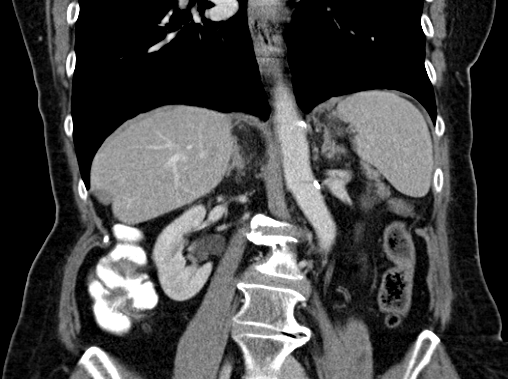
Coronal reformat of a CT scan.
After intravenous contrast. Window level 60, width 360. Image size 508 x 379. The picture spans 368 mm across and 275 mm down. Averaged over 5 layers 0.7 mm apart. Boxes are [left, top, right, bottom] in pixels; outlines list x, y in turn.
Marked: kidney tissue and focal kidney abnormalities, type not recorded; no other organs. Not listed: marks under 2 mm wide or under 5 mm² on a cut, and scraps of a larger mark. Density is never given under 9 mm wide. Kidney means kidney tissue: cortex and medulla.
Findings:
Right kidney tissue: outline [198, 204, 203, 204, 206, 208, 206, 217, 199, 227, 191, 231, 191, 234, 187, 239, 187, 243, 183, 250, 185, 259, 184, 265, 189, 269, 195, 271, 198, 270, 206, 262, 212, 262, 212, 272, 202, 289, 194, 297, 186, 301, 173, 301, 165, 293, 158, 280, 157, 270, 152, 260, 152, 254, 154, 251, 153, 247, 157, 238, 166, 226, 176, 220, 189, 208]. Only the very edge of the left kidney is cut.
No abnormality is recorded in the right kidney on this cut.